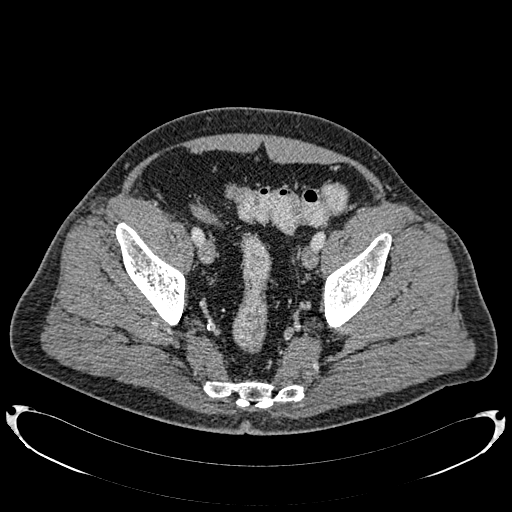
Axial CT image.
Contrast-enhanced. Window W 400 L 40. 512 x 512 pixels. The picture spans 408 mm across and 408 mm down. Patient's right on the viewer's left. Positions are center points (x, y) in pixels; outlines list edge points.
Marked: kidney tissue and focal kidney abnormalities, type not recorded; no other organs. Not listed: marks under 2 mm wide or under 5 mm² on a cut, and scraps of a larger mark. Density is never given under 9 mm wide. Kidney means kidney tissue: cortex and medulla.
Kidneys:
The slice lies below the level of the kidneys, by about 10 cm; no kidney tissue is cut.